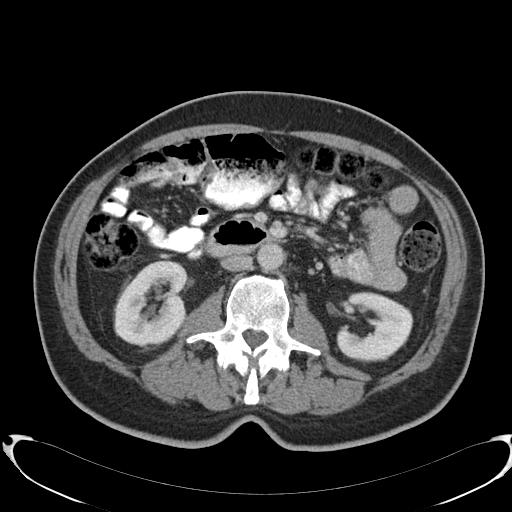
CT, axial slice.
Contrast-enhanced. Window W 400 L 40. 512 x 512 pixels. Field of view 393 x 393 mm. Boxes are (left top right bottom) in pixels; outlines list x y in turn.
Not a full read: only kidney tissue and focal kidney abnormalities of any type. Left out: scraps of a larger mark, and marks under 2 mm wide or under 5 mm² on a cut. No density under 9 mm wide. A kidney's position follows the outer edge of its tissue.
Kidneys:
Right kidney (113 259 190 347). Left kidney (335 291 414 363), at the level of its interpolar region.
No focal abnormality is marked in either kidney on this image.